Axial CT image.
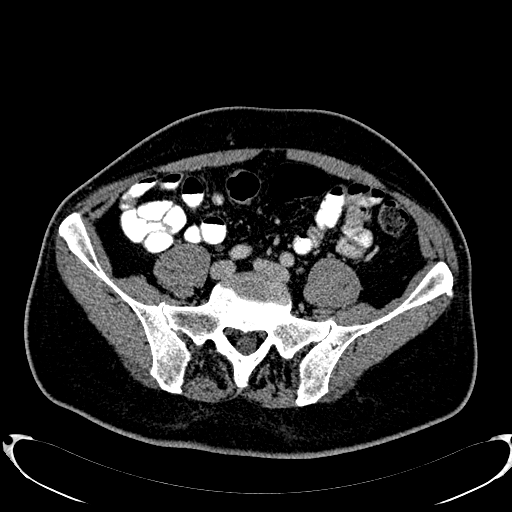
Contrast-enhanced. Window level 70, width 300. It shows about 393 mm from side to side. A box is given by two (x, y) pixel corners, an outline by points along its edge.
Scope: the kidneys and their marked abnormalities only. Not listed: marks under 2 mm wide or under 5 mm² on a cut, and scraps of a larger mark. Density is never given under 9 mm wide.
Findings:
This slice is about 6 cm below the level of the kidneys and shows no kidney.